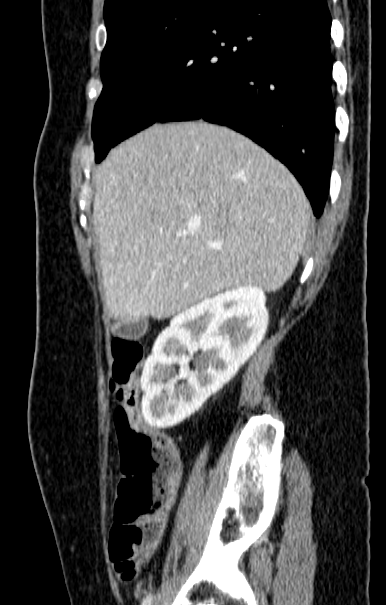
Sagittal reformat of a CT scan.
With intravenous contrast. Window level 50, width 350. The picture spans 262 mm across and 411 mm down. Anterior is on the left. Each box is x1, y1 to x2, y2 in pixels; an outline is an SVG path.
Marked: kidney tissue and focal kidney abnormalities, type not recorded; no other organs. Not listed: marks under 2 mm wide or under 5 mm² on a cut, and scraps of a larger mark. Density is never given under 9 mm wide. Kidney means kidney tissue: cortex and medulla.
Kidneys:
The right renal parenchyma is at x1=139 y1=285 x2=271 y2=430.
No focal abnormality is marked in the right kidney on this image.